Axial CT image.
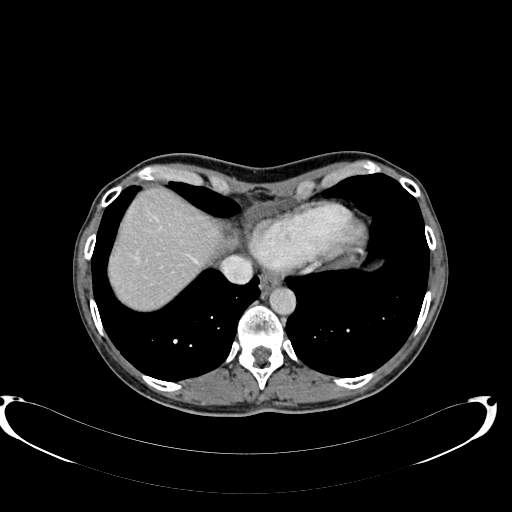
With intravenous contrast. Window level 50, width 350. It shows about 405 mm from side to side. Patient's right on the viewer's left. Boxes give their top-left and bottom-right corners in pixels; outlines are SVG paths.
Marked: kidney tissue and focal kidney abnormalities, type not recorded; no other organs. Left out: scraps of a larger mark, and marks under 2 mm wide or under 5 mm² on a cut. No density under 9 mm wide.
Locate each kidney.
This slice is about 4 cm above the level of the kidney and shows no kidney.
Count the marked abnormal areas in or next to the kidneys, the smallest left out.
None.